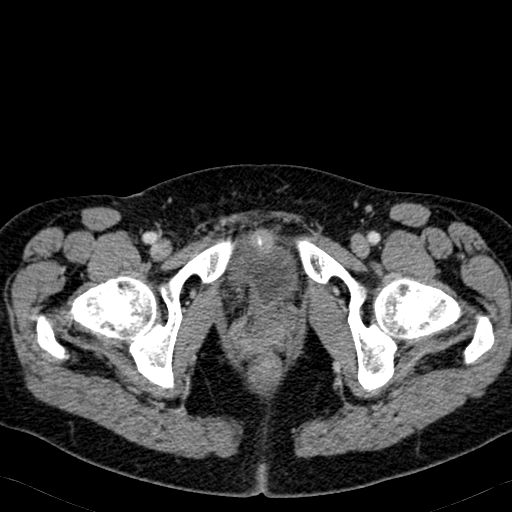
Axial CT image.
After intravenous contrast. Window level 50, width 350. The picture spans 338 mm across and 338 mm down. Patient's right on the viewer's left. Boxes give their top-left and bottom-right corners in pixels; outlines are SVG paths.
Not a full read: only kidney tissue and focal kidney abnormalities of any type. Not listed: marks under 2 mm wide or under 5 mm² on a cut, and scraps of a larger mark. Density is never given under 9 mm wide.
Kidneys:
This slice is roughly 18 cm below the level of the kidneys and shows no kidney.